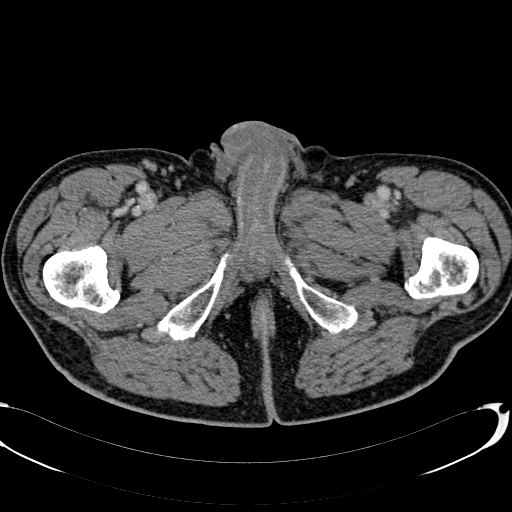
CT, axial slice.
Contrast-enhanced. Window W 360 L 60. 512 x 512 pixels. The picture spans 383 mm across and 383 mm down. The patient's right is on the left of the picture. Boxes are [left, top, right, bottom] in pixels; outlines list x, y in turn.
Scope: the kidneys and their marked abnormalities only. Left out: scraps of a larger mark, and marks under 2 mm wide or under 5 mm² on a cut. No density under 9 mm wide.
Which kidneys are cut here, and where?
This slice is roughly 17 cm below the level of the kidneys and shows no kidney.
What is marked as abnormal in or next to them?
None.